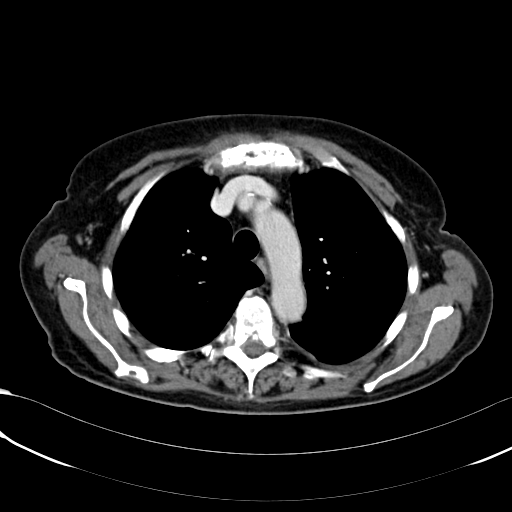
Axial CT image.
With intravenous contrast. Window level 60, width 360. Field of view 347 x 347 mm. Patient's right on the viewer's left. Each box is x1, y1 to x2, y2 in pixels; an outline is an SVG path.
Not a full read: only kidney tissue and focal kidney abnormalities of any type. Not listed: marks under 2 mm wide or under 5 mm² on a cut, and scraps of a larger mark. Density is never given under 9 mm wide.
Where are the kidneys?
The slice lies above the level of the kidneys, by roughly 16 cm; no kidney tissue is cut.
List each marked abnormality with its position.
None.